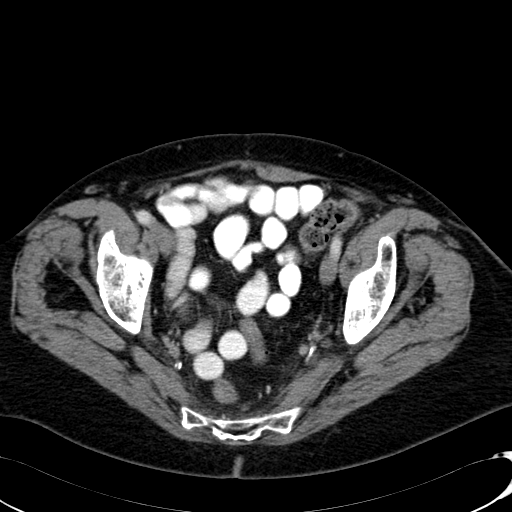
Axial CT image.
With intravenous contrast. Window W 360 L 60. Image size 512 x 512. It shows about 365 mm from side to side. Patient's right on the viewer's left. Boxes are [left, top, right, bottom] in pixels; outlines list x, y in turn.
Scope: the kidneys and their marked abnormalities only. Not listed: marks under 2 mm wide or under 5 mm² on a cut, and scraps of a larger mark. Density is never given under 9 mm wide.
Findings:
No kidney is on this slice, which lies about 10 cm below the level of the kidneys.